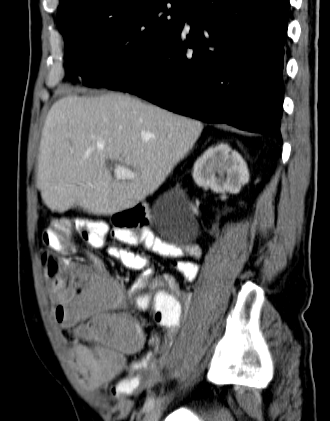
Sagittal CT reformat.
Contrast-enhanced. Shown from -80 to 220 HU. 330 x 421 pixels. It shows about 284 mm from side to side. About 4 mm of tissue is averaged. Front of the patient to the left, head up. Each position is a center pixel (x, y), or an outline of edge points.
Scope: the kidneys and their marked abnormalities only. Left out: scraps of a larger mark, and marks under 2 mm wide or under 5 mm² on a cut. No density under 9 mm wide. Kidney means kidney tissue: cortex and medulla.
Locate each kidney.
Right kidney tissue: outline (216, 143) (229, 143) (231, 148) (244, 157) (245, 163) (249, 171) (249, 179) (248, 183) (243, 185) (241, 190) (237, 193) (219, 193) (211, 188) (198, 186) (194, 181) (192, 171) (197, 157) (207, 148).
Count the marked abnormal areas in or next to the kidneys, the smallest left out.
Two.
The right kidney has an abnormality of 5.0 x 4.1 cm, anterior part, outline (176, 188) (180, 188) (186, 192) (192, 209) (192, 213) (195, 217) (196, 222) (199, 225) (199, 231) (196, 237) (190, 244) (186, 246) (172, 244) (160, 236) (156, 231) (149, 215) (154, 206) (155, 200) (162, 194); attenuation near 15 HU, near water density.
Right renal abnormality, at center (230, 154); under 5 mm on this cut.